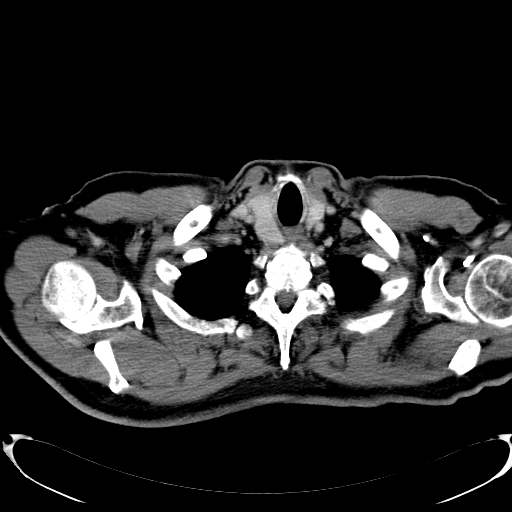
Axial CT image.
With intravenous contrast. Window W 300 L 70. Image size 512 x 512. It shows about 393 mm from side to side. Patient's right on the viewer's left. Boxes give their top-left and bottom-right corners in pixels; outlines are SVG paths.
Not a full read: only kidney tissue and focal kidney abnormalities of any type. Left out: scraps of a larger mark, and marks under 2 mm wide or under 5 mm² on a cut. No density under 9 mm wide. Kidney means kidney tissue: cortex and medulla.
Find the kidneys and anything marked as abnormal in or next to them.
No kidney is on this slice, which lies about 29 cm above the level of the kidneys.